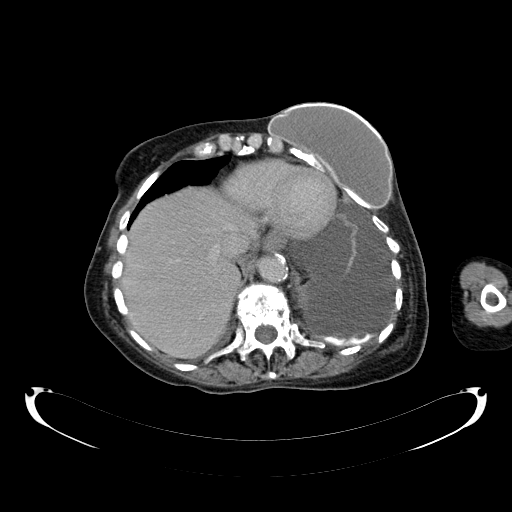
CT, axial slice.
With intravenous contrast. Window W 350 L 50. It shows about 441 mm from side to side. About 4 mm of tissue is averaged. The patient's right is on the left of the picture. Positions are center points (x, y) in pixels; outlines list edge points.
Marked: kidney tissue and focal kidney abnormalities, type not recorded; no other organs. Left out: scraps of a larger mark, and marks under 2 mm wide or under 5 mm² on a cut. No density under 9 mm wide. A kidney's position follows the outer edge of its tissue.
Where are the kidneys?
This slice is less than 3 cm above the level of the kidneys and shows no kidney.
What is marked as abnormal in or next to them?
None.